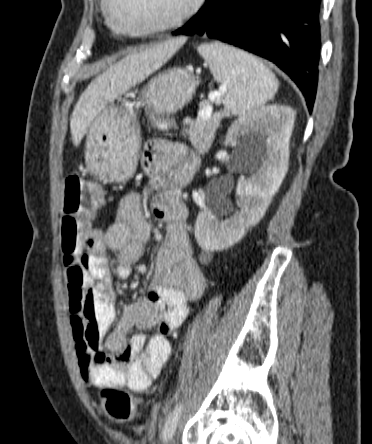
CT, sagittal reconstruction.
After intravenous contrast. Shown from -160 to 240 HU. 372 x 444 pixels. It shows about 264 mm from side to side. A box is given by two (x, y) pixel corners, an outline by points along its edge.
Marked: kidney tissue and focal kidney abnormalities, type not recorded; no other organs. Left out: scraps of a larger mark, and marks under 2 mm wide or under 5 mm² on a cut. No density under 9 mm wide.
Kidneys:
Left kidney tissue: outline (270, 104) (284, 104) (286, 106) (294, 108) (296, 112) (296, 120) (294, 122) (294, 129) (290, 141) (290, 159) (286, 175) (283, 179) (283, 182) (279, 190) (274, 196) (266, 213) (260, 220) (260, 222) (253, 227) (246, 234) (245, 237) (234, 246) (231, 248) (227, 248) (221, 252) (214, 252) (211, 254) (208, 250) (203, 250) (195, 239) (194, 228) (198, 214) (202, 209) (206, 209) (211, 213) (215, 214) (215, 216) (220, 220) (226, 220) (229, 218) (238, 208) (238, 184) (241, 176) (249, 175) (263, 163) (266, 148) (263, 137) (255, 133) (250, 136) (244, 136) (236, 148) (226, 152) (224, 150) (223, 144) (227, 136) (227, 133) (231, 125) (238, 118) (240, 118) (247, 112) (252, 112) (258, 108) (264, 108).
Abnormality of the left kidney, lower pole, 1.2 x 0.8 cm, at (199, 249)-(213, 267).